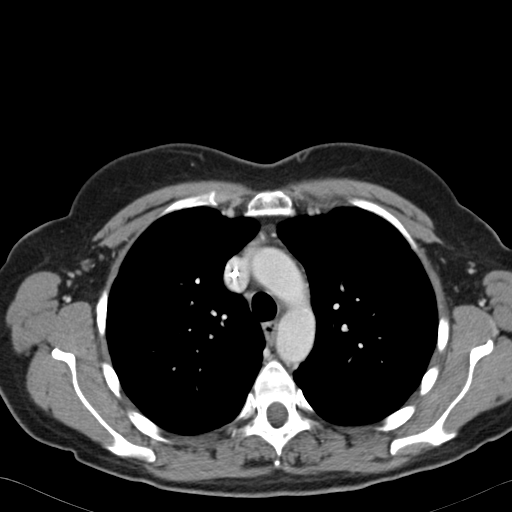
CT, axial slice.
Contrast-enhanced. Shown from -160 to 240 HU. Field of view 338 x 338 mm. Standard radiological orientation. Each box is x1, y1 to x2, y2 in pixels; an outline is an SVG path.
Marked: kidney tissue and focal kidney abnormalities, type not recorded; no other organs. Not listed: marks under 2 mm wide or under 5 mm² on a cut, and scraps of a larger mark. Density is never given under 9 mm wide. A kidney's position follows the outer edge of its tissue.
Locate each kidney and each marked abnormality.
No kidney is on this slice, which lies about 16 cm above the level of the kidneys.